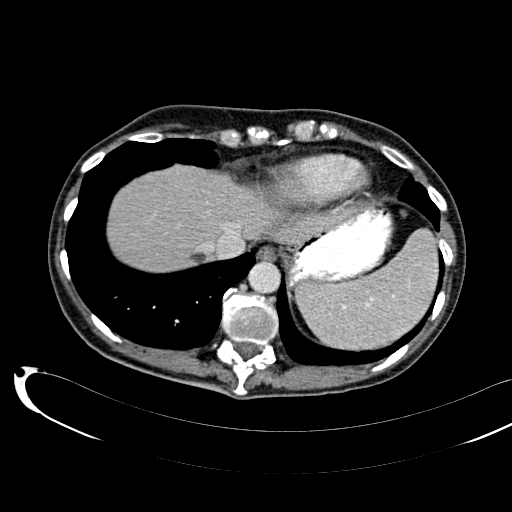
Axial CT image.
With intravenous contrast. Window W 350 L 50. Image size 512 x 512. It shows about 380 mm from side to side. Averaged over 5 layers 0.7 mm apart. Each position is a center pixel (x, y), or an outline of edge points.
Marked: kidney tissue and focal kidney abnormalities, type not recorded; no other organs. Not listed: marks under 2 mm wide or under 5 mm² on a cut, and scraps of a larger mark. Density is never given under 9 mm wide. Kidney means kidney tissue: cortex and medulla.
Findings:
This slice is less than 3 cm above the level of the kidneys and shows no kidney.